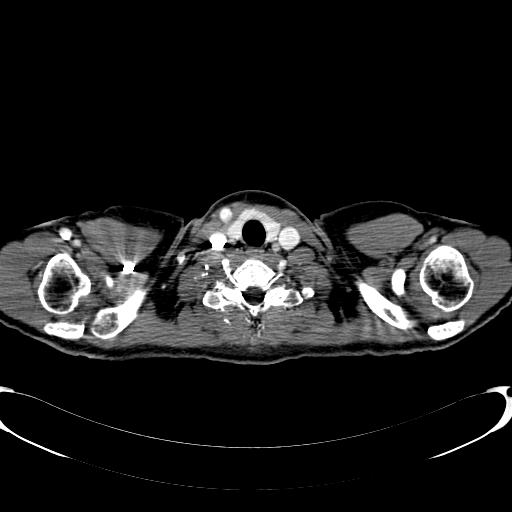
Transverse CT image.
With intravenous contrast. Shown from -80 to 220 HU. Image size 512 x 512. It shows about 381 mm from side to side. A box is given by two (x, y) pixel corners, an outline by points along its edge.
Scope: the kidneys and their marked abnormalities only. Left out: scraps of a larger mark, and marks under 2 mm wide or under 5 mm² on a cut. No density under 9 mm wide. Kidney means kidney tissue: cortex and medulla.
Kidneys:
The slice lies above the level of the kidneys, by about 26 cm; no kidney tissue is cut.